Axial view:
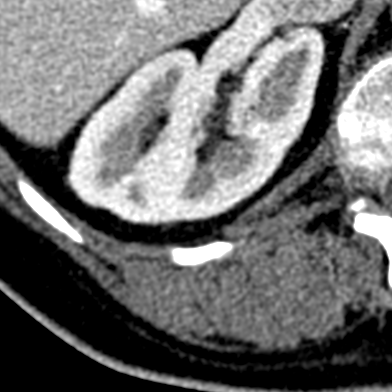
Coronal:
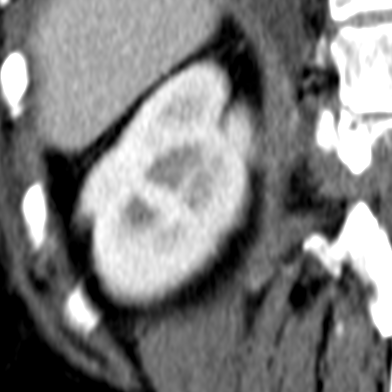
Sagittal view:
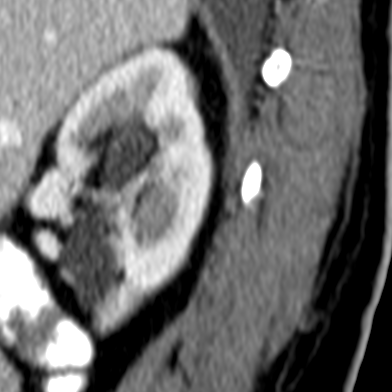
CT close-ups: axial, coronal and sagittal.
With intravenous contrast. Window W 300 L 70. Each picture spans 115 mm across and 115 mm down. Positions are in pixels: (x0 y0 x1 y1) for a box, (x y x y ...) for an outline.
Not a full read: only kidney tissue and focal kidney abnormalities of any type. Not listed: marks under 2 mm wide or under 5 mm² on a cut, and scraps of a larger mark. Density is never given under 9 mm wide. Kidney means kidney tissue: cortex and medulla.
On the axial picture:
Right kidney tissue: (65 25 328 229); the slice crosses its mid portion.
No focal abnormality is marked in the right kidney on this image.
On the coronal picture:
Right kidney tissue: (74 59 259 303).
The right kidney shows no marked focal abnormality here.
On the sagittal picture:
Right kidney tissue: (51 44 216 330).
No focal abnormality is recorded in the right kidney on this cut.